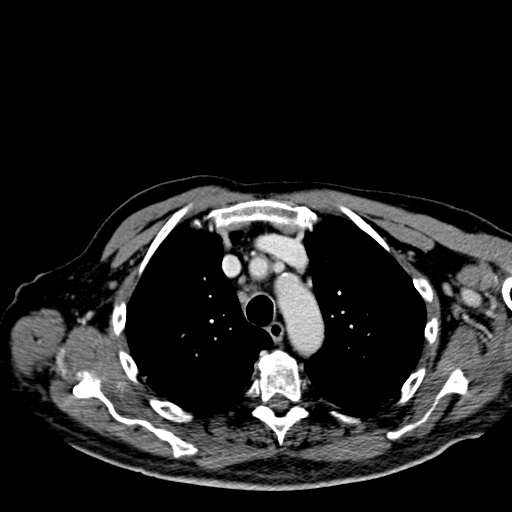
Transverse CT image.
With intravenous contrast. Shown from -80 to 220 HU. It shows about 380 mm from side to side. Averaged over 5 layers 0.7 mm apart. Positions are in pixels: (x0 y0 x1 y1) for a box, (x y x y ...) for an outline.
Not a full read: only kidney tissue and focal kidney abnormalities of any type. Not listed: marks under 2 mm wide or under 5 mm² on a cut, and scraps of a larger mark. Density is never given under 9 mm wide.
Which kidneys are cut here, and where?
The slice lies above the level of the kidney, by roughly 21 cm; no kidney tissue is cut.
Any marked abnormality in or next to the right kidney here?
No.
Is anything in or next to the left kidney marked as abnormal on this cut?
No.